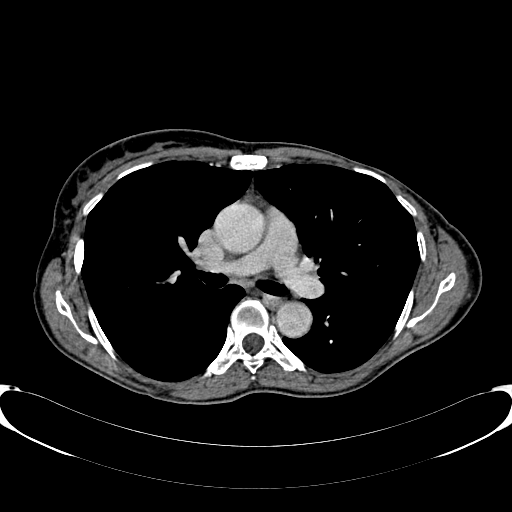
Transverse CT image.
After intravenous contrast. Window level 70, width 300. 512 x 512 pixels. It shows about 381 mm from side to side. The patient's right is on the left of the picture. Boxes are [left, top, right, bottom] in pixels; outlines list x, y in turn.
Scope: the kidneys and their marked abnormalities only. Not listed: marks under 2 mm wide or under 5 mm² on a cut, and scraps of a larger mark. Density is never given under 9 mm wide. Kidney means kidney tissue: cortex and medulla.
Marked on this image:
This slice is roughly 14 cm above the level of the kidneys and shows no kidney.